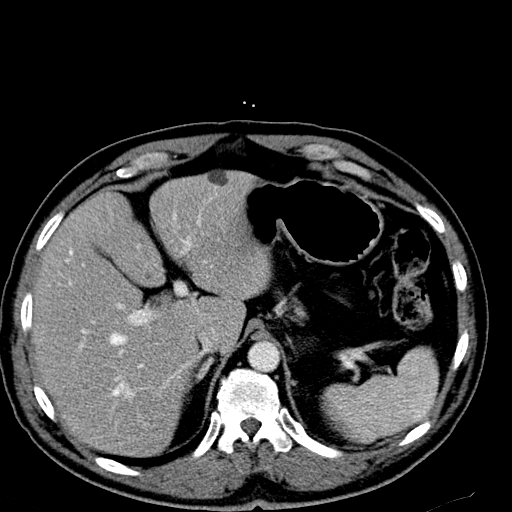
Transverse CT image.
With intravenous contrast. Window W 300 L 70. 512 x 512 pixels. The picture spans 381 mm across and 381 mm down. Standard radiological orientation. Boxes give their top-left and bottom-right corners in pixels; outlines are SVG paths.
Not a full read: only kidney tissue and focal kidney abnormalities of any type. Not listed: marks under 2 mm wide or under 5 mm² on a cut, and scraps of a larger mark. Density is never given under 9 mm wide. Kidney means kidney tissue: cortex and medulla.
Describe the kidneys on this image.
The slice lies above the level of the kidneys, by less than 3 cm; no kidney tissue is cut.